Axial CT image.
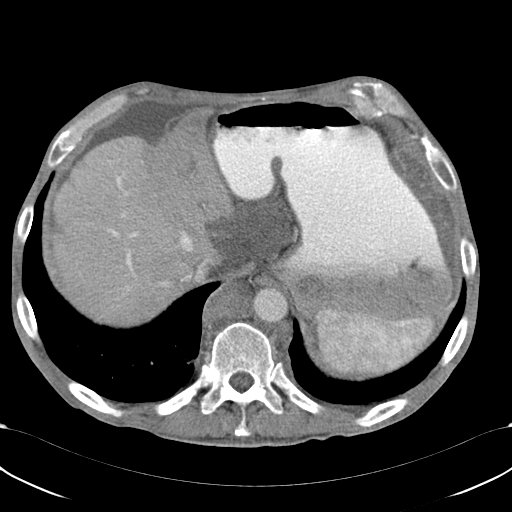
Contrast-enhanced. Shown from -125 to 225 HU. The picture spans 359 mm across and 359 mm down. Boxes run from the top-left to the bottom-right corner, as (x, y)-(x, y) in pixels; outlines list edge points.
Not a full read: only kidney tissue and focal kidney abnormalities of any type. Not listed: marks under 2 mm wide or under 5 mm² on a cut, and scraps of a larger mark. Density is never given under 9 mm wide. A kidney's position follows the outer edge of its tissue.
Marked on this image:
The slice lies above the level of the kidney, by roughly 6 cm; no kidney tissue is cut.